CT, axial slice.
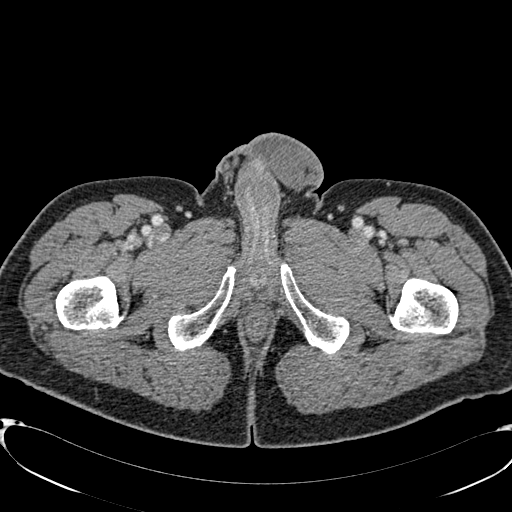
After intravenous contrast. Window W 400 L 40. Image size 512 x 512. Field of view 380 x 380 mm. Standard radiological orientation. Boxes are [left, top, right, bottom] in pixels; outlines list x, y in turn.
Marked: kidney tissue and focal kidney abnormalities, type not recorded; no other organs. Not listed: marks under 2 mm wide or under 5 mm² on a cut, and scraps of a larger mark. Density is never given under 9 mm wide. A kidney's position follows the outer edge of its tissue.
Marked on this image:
The slice lies below the level of the kidney, by about 24 cm; no kidney tissue is cut.